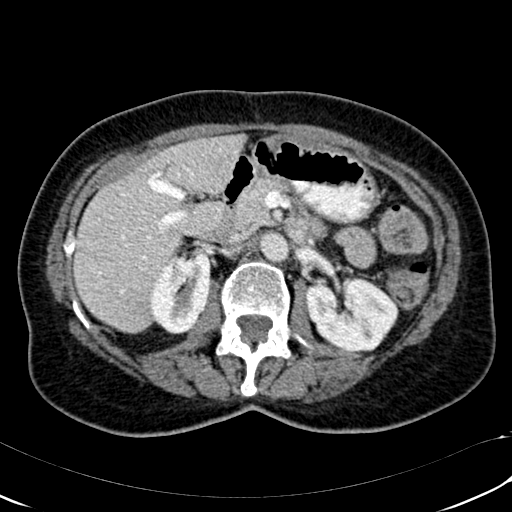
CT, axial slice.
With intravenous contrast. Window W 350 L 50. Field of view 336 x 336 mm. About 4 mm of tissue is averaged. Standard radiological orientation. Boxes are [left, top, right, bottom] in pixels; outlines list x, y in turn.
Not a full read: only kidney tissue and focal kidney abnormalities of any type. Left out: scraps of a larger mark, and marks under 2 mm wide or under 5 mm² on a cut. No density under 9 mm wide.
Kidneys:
Right kidney [148, 250, 212, 335]. Left kidney [305, 278, 400, 353].
No focal abnormality is marked in either kidney on this image.